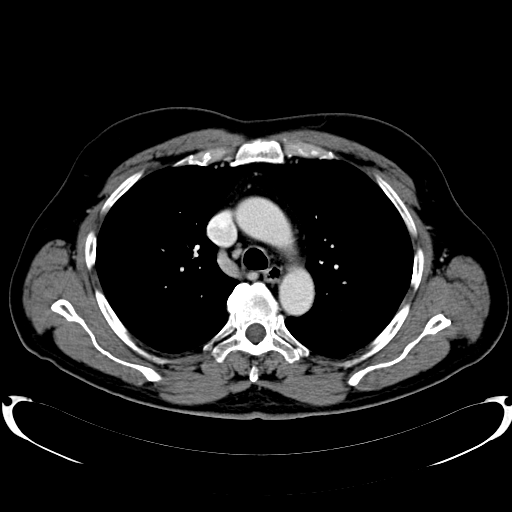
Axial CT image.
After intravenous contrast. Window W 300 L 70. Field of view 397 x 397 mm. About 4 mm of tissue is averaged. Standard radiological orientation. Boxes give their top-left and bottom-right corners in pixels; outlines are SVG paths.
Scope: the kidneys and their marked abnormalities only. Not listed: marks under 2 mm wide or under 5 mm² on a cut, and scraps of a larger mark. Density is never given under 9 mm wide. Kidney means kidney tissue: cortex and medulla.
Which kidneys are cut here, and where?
This slice is about 20 cm above the level of the kidneys and shows no kidney.
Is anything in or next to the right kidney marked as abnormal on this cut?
No.
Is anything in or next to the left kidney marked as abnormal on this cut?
No.